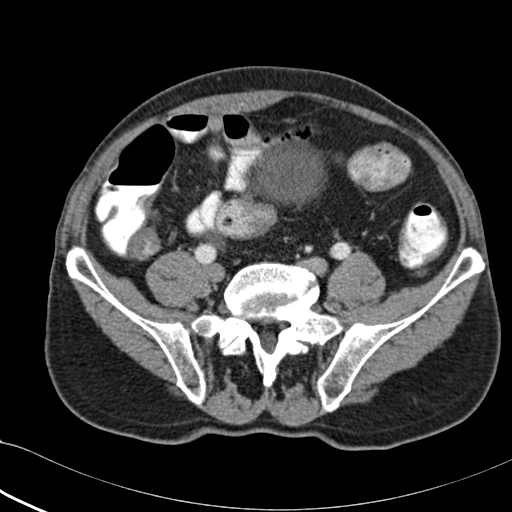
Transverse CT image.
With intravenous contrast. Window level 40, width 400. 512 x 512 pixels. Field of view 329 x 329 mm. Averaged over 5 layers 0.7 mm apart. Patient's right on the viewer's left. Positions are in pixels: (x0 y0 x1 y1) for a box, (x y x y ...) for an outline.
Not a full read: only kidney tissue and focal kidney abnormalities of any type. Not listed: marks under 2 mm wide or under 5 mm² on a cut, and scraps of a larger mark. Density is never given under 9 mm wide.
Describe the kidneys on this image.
The slice lies below the level of the kidney, by roughly 6 cm; no kidney tissue is cut.